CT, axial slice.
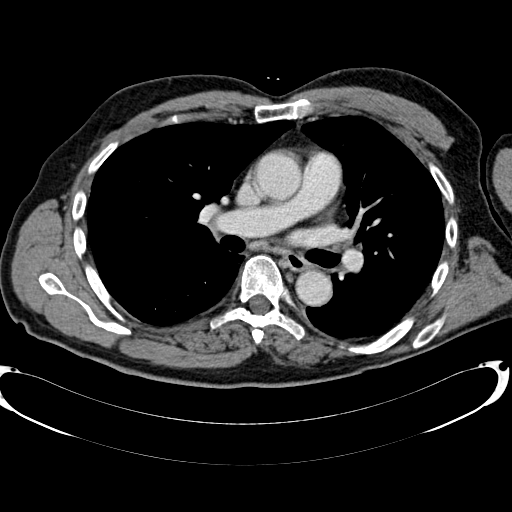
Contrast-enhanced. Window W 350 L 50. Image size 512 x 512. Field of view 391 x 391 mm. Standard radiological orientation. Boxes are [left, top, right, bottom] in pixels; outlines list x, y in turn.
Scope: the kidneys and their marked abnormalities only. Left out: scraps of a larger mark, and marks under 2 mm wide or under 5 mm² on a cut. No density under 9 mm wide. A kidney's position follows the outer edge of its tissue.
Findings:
The slice lies above the level of the kidneys, by about 16 cm; no kidney tissue is cut.